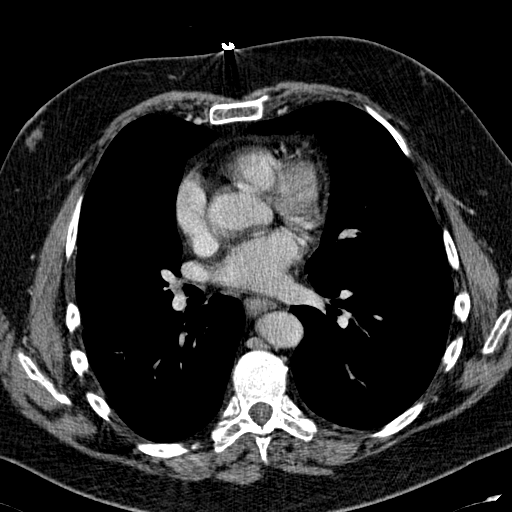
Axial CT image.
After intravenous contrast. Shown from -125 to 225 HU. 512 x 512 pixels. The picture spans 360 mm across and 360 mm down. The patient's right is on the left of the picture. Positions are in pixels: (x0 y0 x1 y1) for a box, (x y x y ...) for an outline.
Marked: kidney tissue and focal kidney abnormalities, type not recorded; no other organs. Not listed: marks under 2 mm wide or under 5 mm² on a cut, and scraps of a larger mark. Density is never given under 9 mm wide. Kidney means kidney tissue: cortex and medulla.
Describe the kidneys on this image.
No kidney is on this slice, which lies about 13 cm above the level of the kidneys.